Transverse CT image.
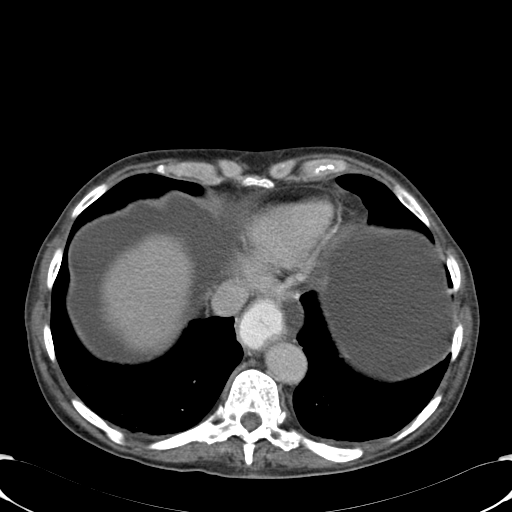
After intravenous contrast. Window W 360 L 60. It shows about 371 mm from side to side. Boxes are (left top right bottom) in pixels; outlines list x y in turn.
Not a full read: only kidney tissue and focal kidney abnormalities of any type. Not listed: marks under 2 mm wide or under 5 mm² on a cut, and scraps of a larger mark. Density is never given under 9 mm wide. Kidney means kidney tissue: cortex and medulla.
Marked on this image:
The slice lies above the level of the kidneys, by about 9 cm; no kidney tissue is cut.